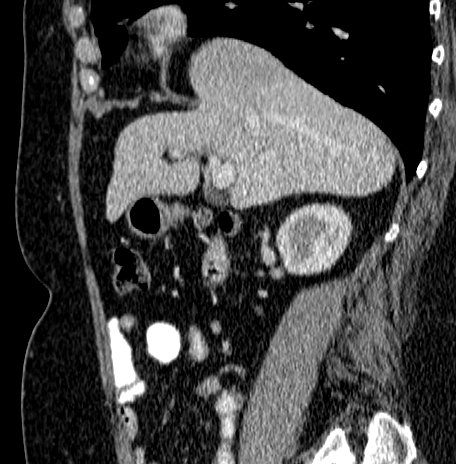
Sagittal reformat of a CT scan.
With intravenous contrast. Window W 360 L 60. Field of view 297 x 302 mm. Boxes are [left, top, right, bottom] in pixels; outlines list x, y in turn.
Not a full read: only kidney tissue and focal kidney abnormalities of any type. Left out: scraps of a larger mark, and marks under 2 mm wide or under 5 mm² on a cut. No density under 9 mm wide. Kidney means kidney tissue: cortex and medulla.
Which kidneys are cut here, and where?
The right renal parenchyma is at [275, 201, 353, 279].
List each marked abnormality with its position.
No focal abnormality is marked in the right kidney on this image.